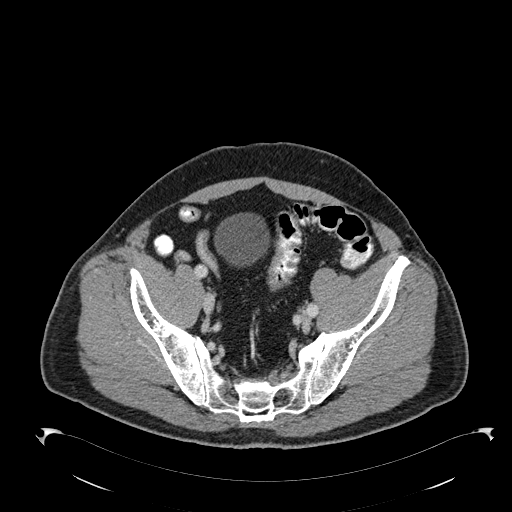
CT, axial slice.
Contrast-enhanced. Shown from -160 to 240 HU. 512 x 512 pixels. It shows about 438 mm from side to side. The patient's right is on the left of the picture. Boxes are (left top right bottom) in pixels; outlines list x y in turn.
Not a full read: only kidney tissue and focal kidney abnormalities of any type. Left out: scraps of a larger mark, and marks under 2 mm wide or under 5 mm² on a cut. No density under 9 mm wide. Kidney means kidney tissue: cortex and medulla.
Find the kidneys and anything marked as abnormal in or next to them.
No kidney is on this slice, which lies about 9 cm below the level of the kidneys.